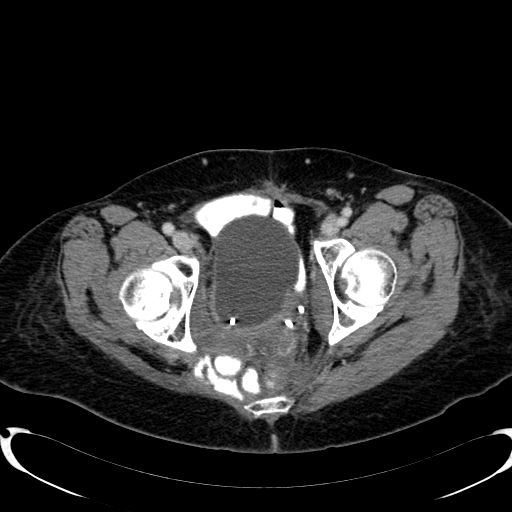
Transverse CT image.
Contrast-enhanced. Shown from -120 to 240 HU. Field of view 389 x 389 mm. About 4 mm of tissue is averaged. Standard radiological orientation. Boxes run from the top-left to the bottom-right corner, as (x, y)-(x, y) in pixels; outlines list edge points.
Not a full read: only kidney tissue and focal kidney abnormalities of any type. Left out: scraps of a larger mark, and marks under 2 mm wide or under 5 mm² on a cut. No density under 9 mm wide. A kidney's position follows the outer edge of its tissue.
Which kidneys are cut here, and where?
No kidney is on this slice, which lies roughly 17 cm below the level of the kidneys.
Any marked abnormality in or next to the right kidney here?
No.
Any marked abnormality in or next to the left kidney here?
No.